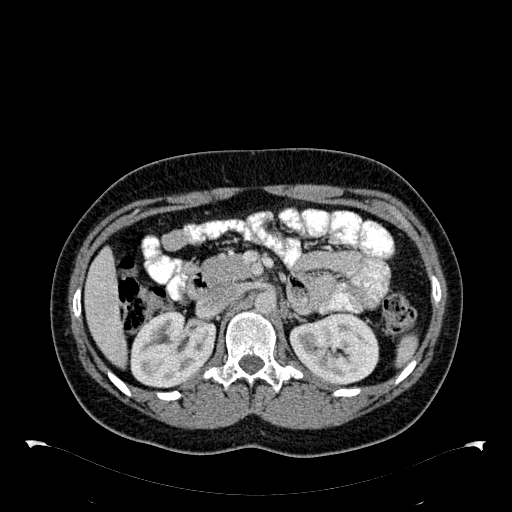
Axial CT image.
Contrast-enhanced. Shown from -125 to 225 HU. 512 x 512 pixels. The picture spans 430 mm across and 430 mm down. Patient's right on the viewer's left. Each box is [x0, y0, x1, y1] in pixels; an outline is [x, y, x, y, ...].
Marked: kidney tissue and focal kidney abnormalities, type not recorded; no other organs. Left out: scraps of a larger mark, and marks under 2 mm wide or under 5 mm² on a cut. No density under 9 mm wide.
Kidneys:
Right kidney tissue: [130, 311, 217, 390], cut through its mid portion. Left kidney [289, 312, 381, 387].
No focal abnormality is marked in either kidney on this image.